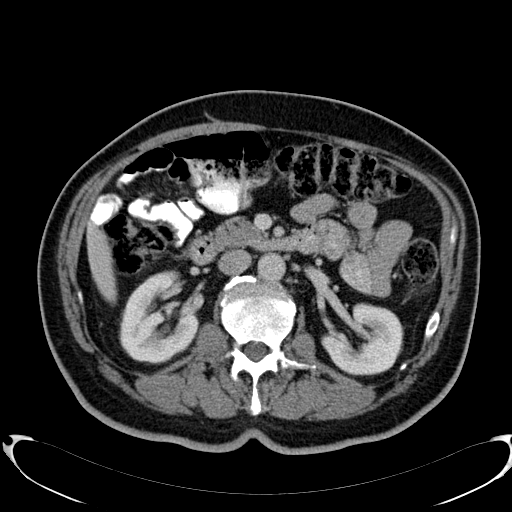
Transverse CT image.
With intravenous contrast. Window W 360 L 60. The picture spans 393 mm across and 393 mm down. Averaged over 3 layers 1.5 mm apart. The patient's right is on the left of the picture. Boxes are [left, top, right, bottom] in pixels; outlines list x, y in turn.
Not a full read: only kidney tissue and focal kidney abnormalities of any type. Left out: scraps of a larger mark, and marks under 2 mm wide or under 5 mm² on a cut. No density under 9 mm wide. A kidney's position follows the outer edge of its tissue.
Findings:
Right kidney tissue: [119, 270, 200, 364], at the level of its interpolar region. Left kidney tissue: [321, 302, 405, 376]; the slice crosses its interpolar region.
No focal abnormality is marked in either kidney on this image.